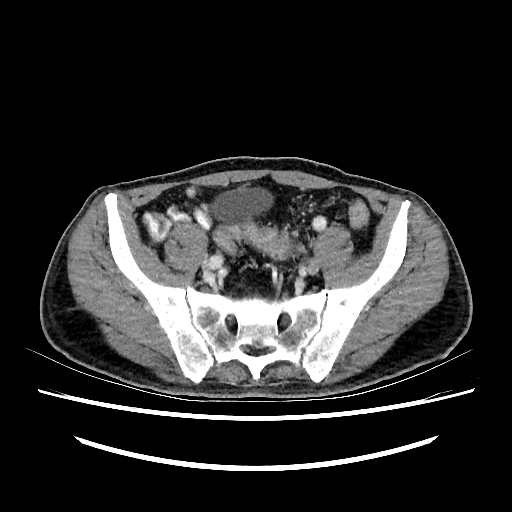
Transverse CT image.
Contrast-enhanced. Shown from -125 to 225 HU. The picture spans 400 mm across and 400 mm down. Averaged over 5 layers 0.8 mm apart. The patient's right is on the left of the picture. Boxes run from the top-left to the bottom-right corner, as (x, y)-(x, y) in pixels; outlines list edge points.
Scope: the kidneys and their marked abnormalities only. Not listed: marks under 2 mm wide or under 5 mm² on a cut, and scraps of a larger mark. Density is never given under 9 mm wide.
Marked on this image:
The slice lies below the level of the kidneys, by about 9 cm; no kidney tissue is cut.